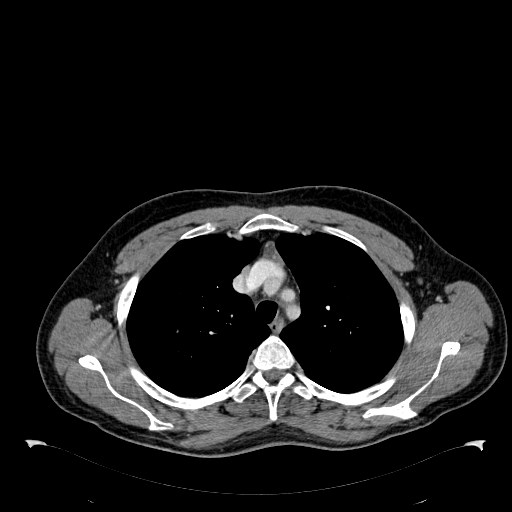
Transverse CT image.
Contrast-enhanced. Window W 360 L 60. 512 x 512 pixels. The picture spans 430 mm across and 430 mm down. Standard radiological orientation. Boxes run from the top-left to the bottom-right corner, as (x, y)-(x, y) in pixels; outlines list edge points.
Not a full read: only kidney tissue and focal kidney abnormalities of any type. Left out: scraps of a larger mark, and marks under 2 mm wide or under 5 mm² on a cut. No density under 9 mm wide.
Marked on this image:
The slice lies above the level of the kidneys, by about 21 cm; no kidney tissue is cut.